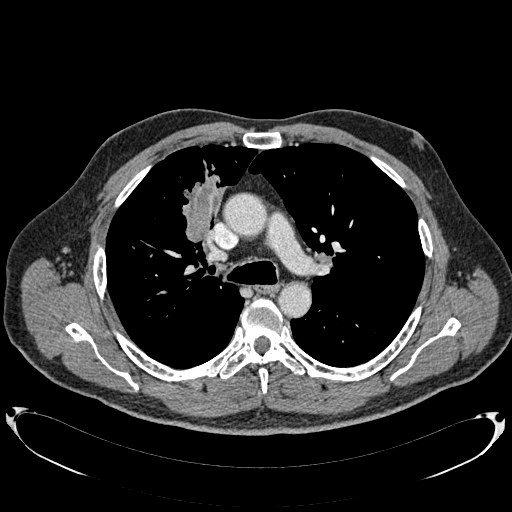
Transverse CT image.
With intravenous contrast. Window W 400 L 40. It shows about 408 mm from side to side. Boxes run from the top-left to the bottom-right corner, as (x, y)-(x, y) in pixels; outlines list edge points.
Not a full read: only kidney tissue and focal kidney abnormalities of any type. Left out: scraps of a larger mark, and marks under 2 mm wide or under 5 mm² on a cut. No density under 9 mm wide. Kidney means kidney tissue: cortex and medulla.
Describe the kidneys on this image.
No kidney is on this slice, which lies about 20 cm above the level of the kidneys.